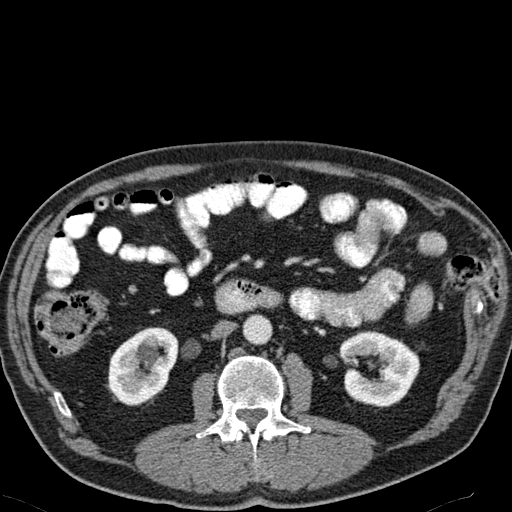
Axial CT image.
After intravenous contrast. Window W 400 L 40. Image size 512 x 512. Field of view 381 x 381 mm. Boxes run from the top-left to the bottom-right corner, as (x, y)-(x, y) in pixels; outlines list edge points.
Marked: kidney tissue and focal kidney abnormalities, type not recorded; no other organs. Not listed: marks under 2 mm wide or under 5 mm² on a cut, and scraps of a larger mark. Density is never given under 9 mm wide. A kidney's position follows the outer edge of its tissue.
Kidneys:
Right kidney tissue: (107, 326)-(179, 406). Left kidney (338, 329)-(421, 408).
No lesion is recorded in the right kidney on this cut.